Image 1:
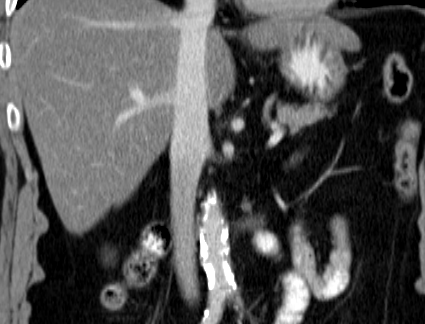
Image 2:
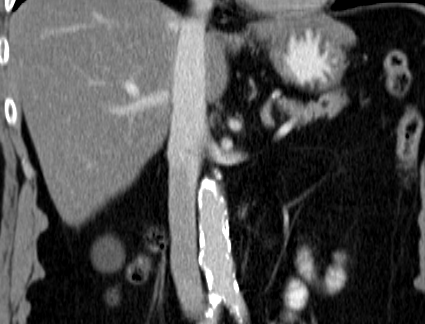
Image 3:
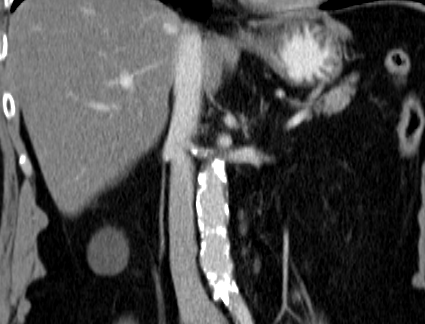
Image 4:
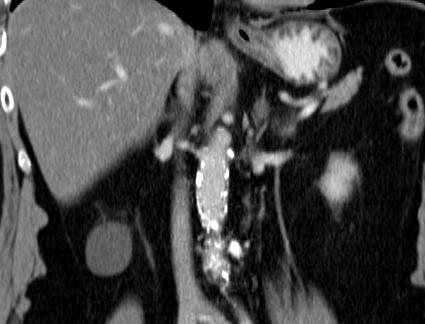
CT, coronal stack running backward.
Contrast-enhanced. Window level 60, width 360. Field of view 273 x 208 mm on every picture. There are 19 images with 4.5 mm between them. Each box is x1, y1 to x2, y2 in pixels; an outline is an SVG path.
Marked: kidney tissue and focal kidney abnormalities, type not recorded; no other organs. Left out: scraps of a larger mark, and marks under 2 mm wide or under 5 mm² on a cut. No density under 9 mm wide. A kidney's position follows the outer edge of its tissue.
The left kidney comes into view on image 4. A focal abnormality on the right continues beyond image 4.
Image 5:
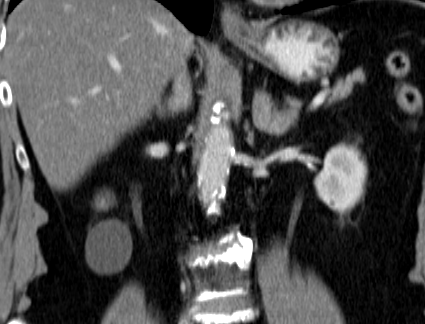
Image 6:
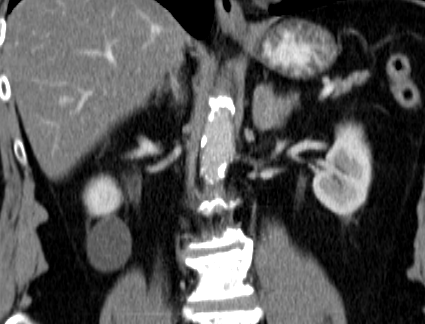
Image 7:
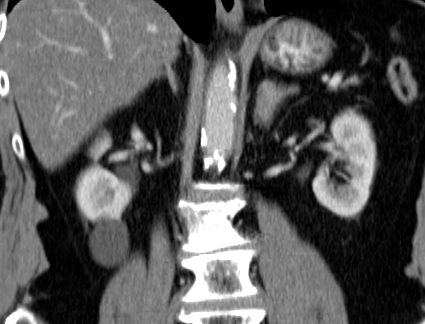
Right kidney: first seen on image 6. On image 7, left kidney x1=310 y1=113 x2=377 y2=219. The right kidney shows a focal abnormality that goes on past image 7.
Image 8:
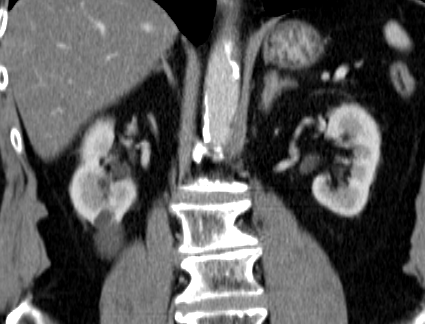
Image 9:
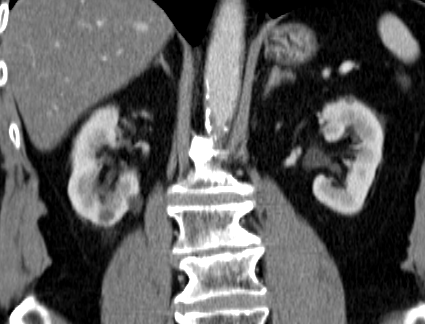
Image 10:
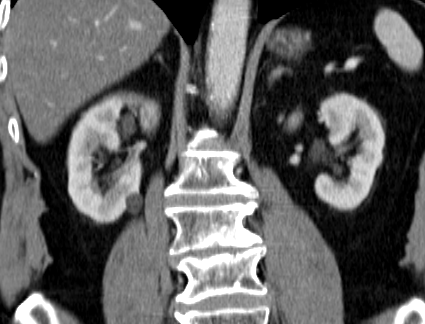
On image 10, right kidney outline M113 96L120 98H137L142 101H151L156 104L158 119L152 126H146L143 123L140 109L136 105L127 102L116 120V133L119 143L118 149L112 150L105 147H101L91 154L93 181L96 184V186L101 189V192L104 195L112 187L114 183L120 180L123 170L126 166L132 162H137L141 166V182L139 187V193L132 194L128 198L126 210L116 220L111 222H99L92 219L79 210L75 206L69 195L68 182L70 175L68 172V156L70 143L76 131L75 127L82 120L85 111L100 101Z and left kidney x1=313 y1=95 x2=387 y2=212. Focal abnormality of the right kidney, lower pole, 37 mm, seen from image 1 to 9; on image 5 it is at x1=84 y1=218 x2=133 y2=276; mean about 10 HU, near water density. Focal abnormality of the left kidney, anterolateral part, at the junction of the interpolar region and upper pole, 7 mm, seen on image 9, x1=343 y1=95 x2=356 y2=106. Another focal abnormality on the right continues beyond image 10.
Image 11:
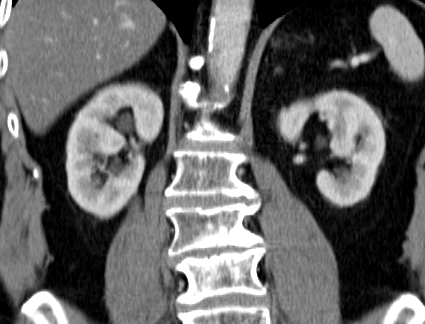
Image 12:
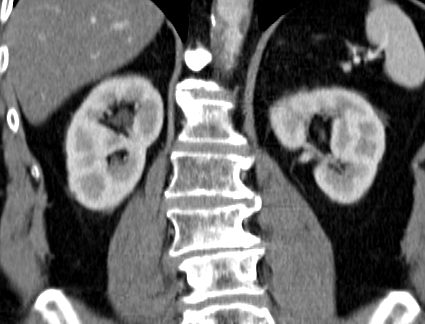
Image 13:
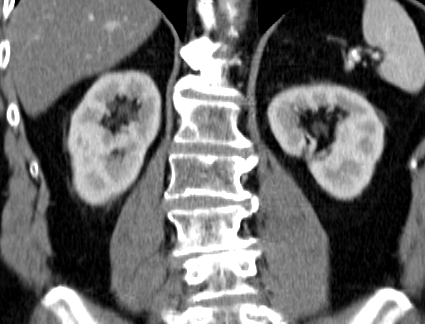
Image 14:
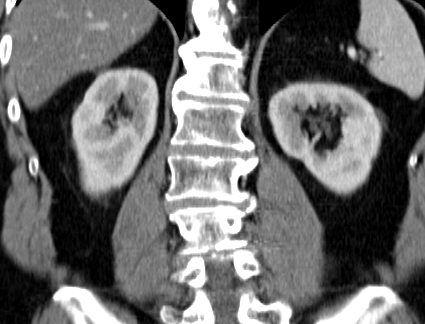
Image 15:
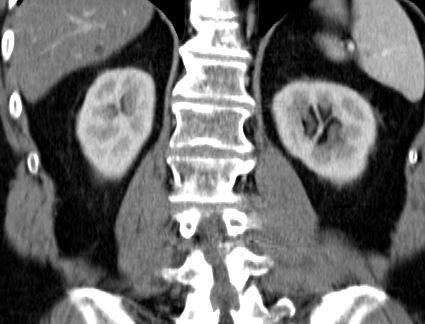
On image 14, right kidney x1=71 y1=66 x2=160 y2=195 and left kidney x1=267 y1=79 x2=381 y2=194. Focal abnormality of the right kidney, medial lower pole, 13 mm, seen from image 9 to 11; on image 10 it is at x1=126 y1=193 x2=144 y2=215; attenuation near 5 HU, near water density.
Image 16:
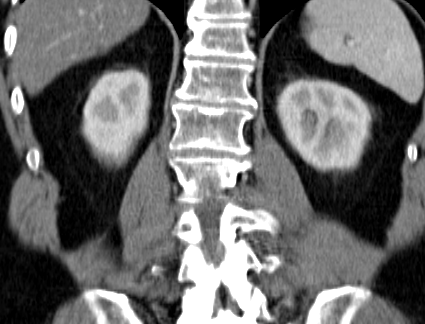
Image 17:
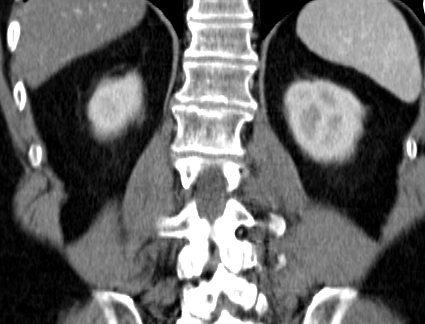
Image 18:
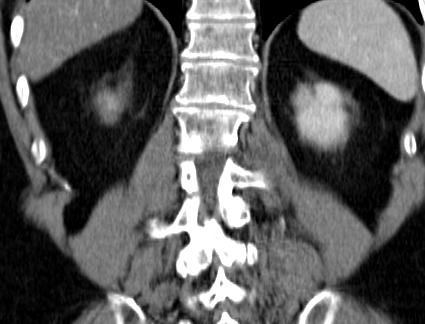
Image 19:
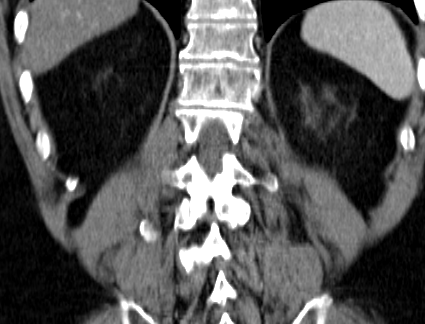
Image 17: right kidney x1=85 y1=75 x2=144 y2=138 and left kidney x1=286 y1=77 x2=364 y2=162. No focal abnormality is marked on images 16 to 19. Left kidney: last seen on image 18. The right kidney ends on image 18.
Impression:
Right kidney: about 11 cm long, about 110 mL of kidney tissue, two marked focal abnormalities.
The left kidney measures about 10.5 cm from pole to pole (tissue volume about 130 mL), with one marked focal abnormality seen on these images.